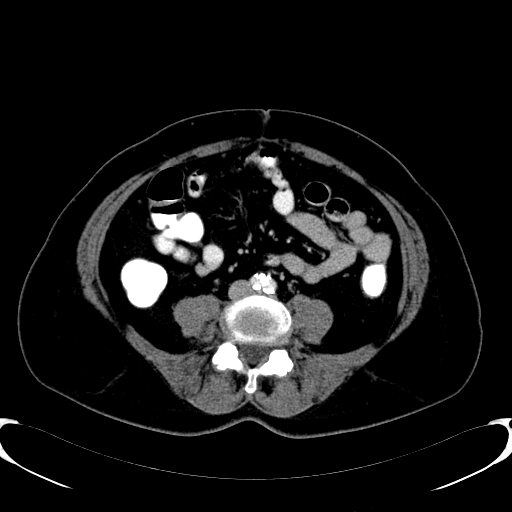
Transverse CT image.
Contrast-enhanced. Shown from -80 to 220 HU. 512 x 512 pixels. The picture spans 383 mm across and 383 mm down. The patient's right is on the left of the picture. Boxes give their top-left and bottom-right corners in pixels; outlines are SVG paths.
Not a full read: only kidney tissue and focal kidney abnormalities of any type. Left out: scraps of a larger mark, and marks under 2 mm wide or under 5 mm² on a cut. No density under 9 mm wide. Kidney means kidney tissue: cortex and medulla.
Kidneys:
This slice is less than 3 cm below the level of the kidneys and shows no kidney.